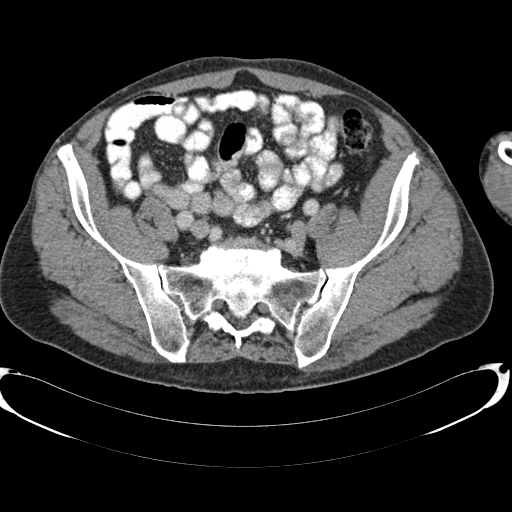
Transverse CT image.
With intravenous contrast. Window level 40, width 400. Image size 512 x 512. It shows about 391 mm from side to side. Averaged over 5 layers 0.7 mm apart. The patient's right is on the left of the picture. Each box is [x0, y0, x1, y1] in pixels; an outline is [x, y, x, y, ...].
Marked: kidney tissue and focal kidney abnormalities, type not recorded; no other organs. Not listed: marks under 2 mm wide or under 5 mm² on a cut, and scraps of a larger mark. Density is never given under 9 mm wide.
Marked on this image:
No kidney is on this slice, which lies about 8 cm below the level of the kidneys.